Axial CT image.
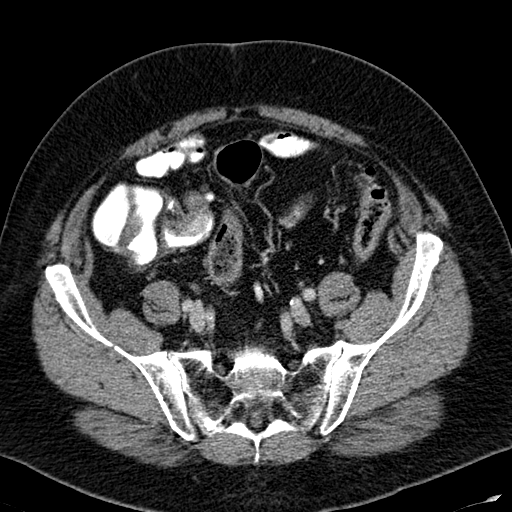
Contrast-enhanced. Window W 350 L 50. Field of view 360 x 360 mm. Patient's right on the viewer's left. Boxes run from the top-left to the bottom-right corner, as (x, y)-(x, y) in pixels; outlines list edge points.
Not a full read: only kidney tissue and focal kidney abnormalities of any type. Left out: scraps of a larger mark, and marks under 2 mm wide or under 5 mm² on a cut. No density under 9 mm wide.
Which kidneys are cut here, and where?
The slice lies below the level of the kidneys, by roughly 9 cm; no kidney tissue is cut.
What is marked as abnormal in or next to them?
None.